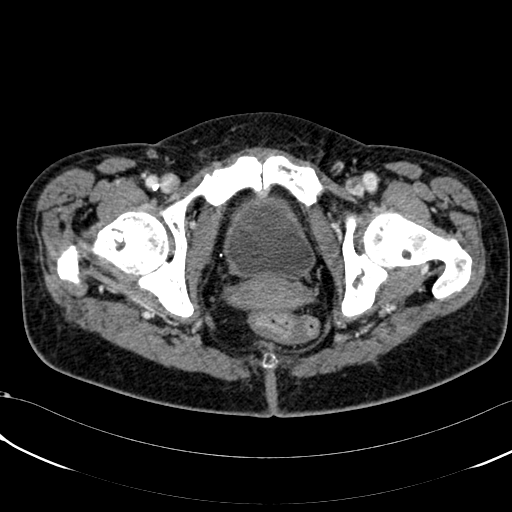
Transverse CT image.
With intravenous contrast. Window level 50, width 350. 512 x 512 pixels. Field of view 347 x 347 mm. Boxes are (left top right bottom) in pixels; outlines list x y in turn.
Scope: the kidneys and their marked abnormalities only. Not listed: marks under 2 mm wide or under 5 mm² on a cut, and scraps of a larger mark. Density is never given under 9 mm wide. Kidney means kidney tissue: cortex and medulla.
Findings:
No kidney is on this slice, which lies roughly 15 cm below the level of the kidneys.